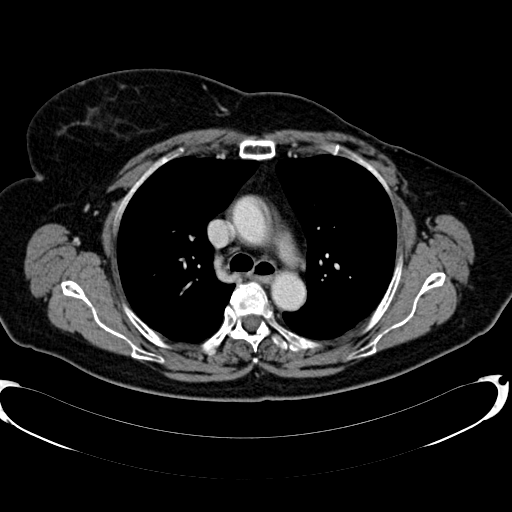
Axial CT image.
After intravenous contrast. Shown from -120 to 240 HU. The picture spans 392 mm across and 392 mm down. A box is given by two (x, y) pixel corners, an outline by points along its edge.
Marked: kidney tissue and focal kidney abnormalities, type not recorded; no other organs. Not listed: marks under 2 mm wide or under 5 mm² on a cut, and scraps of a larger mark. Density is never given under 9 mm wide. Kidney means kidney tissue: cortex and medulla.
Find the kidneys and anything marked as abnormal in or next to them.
The slice lies above the level of the kidneys, by roughly 16 cm; no kidney tissue is cut.